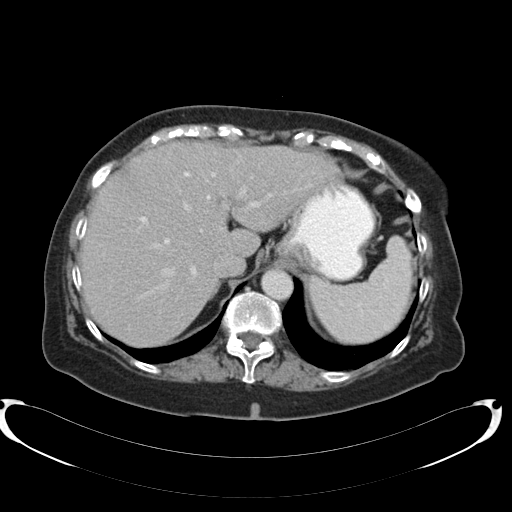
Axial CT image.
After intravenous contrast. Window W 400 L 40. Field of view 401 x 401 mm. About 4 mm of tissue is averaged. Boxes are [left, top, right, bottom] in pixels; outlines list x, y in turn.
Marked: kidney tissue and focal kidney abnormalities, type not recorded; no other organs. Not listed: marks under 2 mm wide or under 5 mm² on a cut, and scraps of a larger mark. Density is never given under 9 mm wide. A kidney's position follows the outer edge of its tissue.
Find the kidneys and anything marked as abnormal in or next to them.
This slice is less than 3 cm above the level of the kidneys and shows no kidney.